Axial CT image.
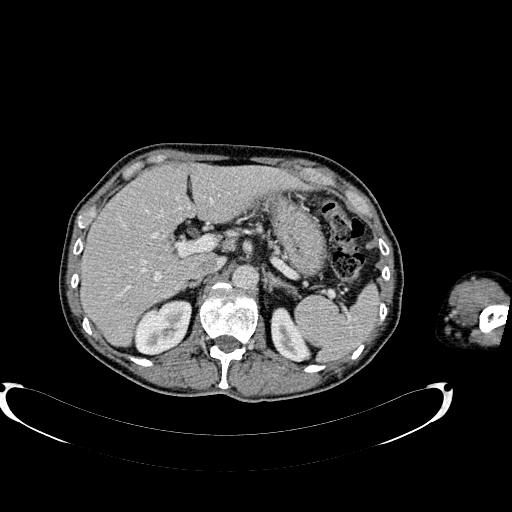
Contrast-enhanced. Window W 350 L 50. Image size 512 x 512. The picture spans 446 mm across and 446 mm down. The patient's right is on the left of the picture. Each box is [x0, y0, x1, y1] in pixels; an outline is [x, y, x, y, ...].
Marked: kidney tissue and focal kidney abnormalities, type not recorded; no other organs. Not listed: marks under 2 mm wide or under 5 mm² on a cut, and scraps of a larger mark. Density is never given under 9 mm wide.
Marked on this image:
Right kidney tissue: [134, 298, 194, 357], cut through its upper pole. The left renal parenchyma is at [269, 306, 313, 364], cut through its upper pole.
No focal abnormality is marked in either kidney on this image.